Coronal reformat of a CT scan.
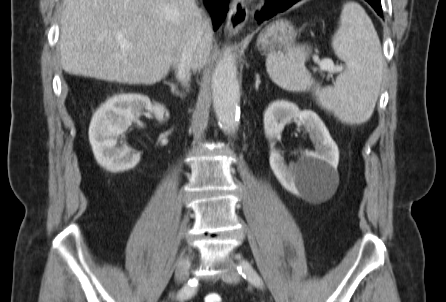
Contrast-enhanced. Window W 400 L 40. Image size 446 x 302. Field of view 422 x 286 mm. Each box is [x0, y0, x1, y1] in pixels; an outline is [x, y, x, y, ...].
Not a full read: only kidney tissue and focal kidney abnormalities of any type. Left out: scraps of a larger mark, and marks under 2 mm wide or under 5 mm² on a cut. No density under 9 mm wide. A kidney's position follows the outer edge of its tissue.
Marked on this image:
Right kidney tissue: [87, 92, 167, 175]. Left kidney tissue: in two parts, outline [281, 100, 294, 103, 301, 110, 309, 109, 319, 115, 327, 127, 334, 142, 338, 146, 338, 170, 325, 160, 316, 157, 310, 156, 300, 158, 301, 153, 303, 152, 313, 151, 315, 149, 315, 145, 303, 125, 299, 122, 298, 117, 295, 117, 288, 123, 285, 126, 282, 133, 278, 135, 276, 139, 268, 139, 264, 126, 265, 111, 271, 103] and outline [272, 149, 281, 155, 285, 164, 288, 167, 290, 167, 292, 163, 297, 161, 294, 172, 294, 184, 297, 188, 298, 195, 295, 195, 287, 190, 275, 177, 270, 165, 270, 154].
48 by 42 mm focal lesion of the left kidney, lateral lower third, outline [310, 156, 326, 160, 337, 170, 338, 173, 339, 185, 334, 195, 321, 204, 307, 203, 299, 195, 294, 185, 294, 172, 298, 160, 300, 158]; mean about 5 HU, near water density.
No focal abnormality is marked in the right kidney on this image.